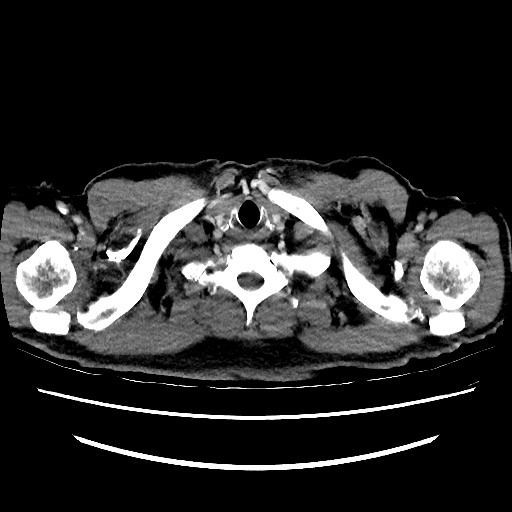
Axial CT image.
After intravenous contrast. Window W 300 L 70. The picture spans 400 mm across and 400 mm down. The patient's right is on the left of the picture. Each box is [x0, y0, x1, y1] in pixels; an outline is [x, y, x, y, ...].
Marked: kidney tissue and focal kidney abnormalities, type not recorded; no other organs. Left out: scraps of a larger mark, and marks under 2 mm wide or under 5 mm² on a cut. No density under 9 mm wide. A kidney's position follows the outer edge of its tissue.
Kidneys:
The slice lies above the level of the kidneys, by roughly 24 cm; no kidney tissue is cut.